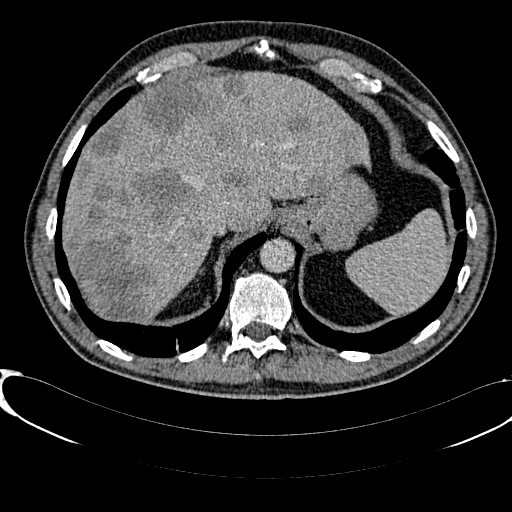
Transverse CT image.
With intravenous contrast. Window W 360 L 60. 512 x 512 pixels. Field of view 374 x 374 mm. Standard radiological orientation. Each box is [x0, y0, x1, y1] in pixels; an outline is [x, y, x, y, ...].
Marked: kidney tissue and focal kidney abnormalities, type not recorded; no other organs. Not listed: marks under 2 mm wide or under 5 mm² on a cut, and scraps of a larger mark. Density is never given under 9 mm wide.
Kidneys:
No kidney is on this slice, which lies less than 3 cm above the level of the kidneys.